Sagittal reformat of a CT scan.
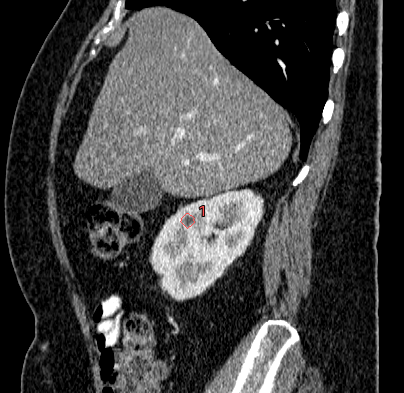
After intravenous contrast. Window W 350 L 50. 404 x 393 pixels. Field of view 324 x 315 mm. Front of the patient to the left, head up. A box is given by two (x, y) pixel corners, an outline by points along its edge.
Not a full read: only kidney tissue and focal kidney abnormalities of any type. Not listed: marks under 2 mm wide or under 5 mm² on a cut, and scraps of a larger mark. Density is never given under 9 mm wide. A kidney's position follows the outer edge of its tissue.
Right kidney tissue: outline (240, 189) (250, 189) (260, 195) (262, 200) (262, 221) (256, 226) (254, 236) (244, 247) (244, 251) (222, 271) (222, 274) (218, 277) (218, 279) (216, 279) (209, 287) (197, 296) (193, 296) (191, 298) (184, 298) (180, 302) (173, 296) (170, 296) (168, 292) (163, 292) (163, 281) (165, 279) (165, 277) (158, 273) (152, 255) (155, 251) (155, 243) (158, 242) (159, 236) (162, 233) (169, 219) (187, 206) (192, 206) (198, 202) (203, 202) (205, 200) (211, 200) (213, 198) (220, 196) (223, 193) (233, 193).
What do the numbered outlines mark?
1. Focal abnormality of the right kidney, anterior part, 9 x 8 mm.